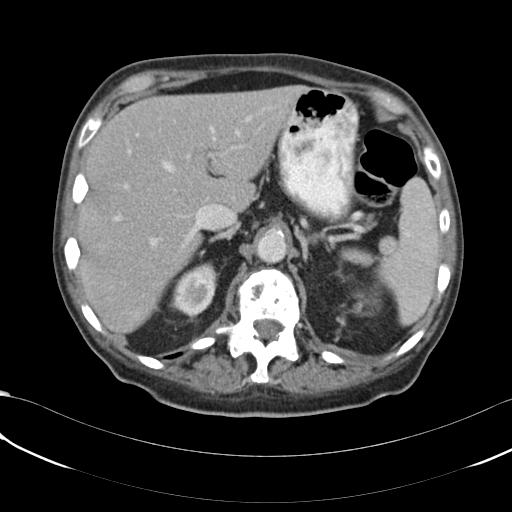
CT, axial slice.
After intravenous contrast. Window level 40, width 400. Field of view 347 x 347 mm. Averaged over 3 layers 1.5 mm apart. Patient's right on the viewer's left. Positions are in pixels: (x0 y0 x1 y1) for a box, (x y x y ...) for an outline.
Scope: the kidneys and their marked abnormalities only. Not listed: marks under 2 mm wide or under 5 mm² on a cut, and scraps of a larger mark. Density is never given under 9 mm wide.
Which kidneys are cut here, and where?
The right renal parenchyma is at (171 264 217 316), at the level of its upper third. Left kidney tissue: (343 248 372 266).
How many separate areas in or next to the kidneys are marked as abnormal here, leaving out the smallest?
One.
Left renal focal lesion, at (355 292 379 312); only its edge is cut here.
The right kidney shows no marked focal lesion here.